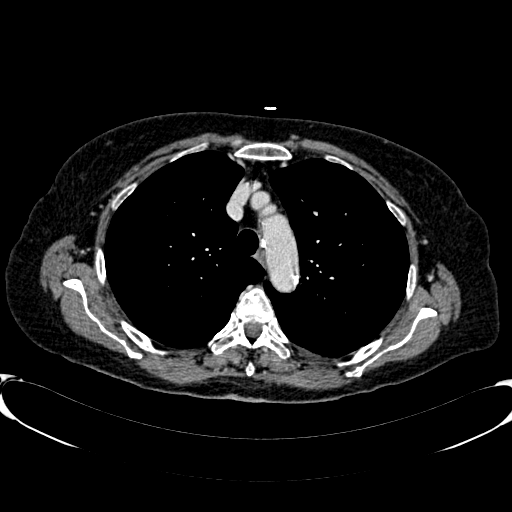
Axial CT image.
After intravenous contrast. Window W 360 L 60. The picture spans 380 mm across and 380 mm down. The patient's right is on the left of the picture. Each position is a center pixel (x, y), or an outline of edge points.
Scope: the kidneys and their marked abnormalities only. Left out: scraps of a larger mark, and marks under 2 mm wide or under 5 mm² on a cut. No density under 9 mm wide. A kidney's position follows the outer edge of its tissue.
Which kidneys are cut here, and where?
The slice lies above the level of the kidney, by about 23 cm; no kidney tissue is cut.
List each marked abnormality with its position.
None.